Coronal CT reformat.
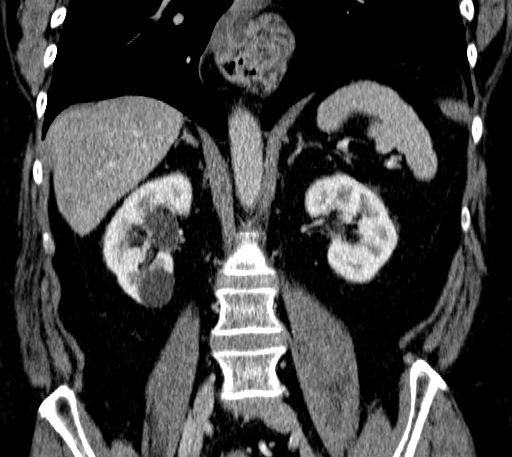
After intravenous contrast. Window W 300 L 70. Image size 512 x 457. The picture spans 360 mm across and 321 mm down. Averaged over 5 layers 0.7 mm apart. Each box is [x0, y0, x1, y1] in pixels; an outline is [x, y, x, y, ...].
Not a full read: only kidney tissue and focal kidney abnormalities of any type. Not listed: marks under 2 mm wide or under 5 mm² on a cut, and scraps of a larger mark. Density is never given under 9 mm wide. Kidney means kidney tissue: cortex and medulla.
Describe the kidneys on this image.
Right kidney tissue: in two parts, outline [175, 174, 181, 174, 185, 176, 189, 180, 191, 186, 192, 198, 188, 212, 185, 214, 179, 214, 172, 207, 168, 205, 163, 205, 150, 211, 143, 221, 138, 226, 133, 228, 129, 235, 129, 244, 132, 247, 138, 248, 143, 252, 143, 260, 138, 266, 140, 269, 140, 273, 138, 275, 138, 290, 142, 302, 138, 303, 134, 300, 133, 297, 127, 295, 116, 277, 108, 267, 104, 258, 103, 251, 104, 237, 111, 220, 124, 201, 132, 192, 143, 184, 152, 180] and outline [161, 251, 168, 252, 171, 255, 174, 261, 174, 269, 172, 273, 168, 273, 165, 271, 162, 267, 154, 267, 153, 266, 155, 262, 156, 257, 159, 252]. Left kidney [304, 172, 400, 285].
[{"finding": "focal abnormality", "kidney": "right", "site": "medial lower third", "size": "30 by 28 mm", "density": "average density 10 HU, darker than the nearby kidney tissue (about 145 HU)", "location": "outline [154, 267, 163, 267, 176, 280, 171, 300, 162, 307, 147, 307, 143, 305, 138, 292, 138, 274, 143, 269, 152, 269]"}]
No focal abnormality is recorded in the left kidney on this cut.